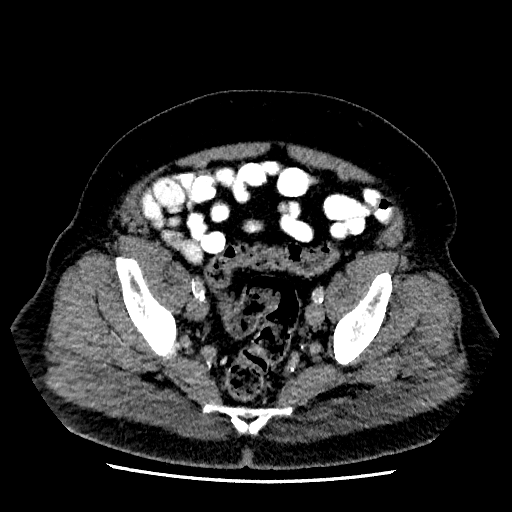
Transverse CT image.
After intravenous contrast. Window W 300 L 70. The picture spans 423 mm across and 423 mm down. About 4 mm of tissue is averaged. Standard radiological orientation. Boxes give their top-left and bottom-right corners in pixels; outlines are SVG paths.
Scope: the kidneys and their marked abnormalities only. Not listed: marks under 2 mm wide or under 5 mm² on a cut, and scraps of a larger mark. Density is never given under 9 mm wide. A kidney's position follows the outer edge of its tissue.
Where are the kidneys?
This slice is about 9 cm below the level of the kidneys and shows no kidney.
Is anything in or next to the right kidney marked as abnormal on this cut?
No.
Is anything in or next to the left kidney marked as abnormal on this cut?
No.